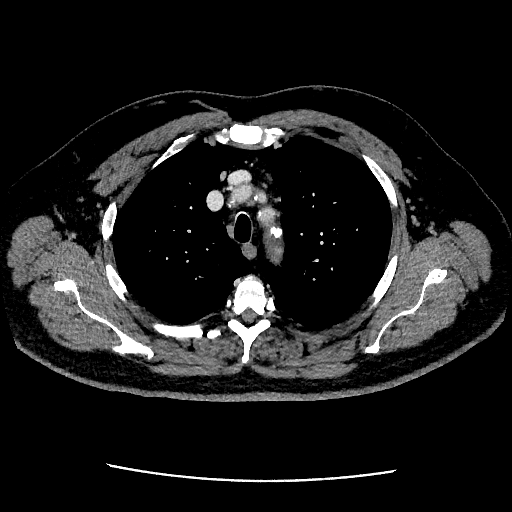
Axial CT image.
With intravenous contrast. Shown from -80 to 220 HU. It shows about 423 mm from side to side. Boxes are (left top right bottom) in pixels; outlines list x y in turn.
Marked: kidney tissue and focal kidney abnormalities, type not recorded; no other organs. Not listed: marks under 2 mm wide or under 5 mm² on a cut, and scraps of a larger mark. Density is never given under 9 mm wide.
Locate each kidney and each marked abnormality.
The slice lies above the level of the kidneys, by roughly 21 cm; no kidney tissue is cut.